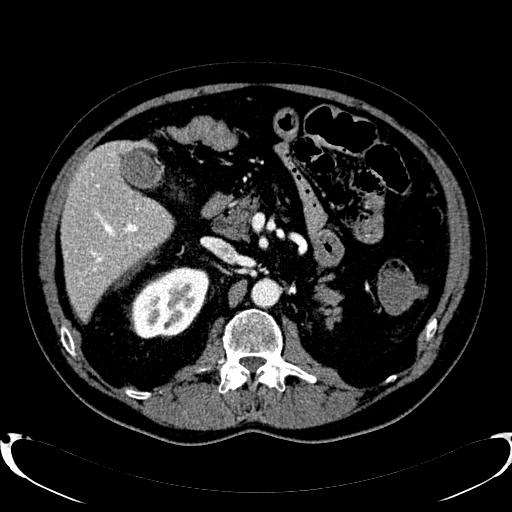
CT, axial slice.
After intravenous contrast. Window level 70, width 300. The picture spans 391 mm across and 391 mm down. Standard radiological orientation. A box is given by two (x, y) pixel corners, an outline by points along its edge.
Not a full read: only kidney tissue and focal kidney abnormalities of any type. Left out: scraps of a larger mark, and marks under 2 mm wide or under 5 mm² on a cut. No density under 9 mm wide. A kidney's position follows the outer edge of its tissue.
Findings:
Right kidney tissue: outline (182, 268) (189, 268) (190, 270) (204, 272) (207, 275) (208, 287) (206, 300) (204, 301) (202, 308) (196, 314) (194, 320) (191, 322) (190, 325) (186, 329) (180, 331) (179, 333) (171, 336) (163, 336) (165, 335) (159, 334) (157, 337) (143, 339) (137, 334) (134, 322) (132, 321) (132, 308) (134, 307) (136, 297) (147, 285) (155, 282) (162, 276) (169, 274) (170, 272) (175, 270) (181, 270), at the level of its upper pole. The left kidney is not seen on this cut.
- 7 x 5 mm abnormality of the right kidney, posterior part, at (162, 320)-(172, 331).